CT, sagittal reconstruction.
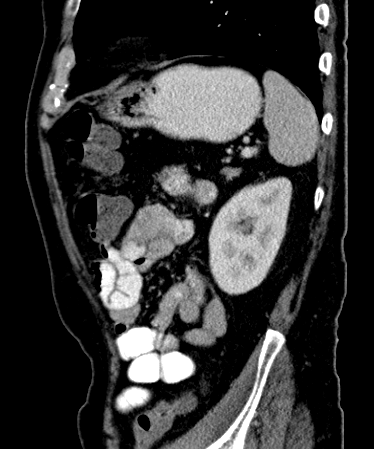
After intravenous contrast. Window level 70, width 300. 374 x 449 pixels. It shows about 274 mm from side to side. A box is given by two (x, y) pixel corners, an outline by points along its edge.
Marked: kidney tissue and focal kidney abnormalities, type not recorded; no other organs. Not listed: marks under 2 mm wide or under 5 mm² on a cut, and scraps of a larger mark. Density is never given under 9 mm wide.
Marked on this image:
Left kidney tissue: (207, 177)-(294, 297).
No focal abnormality is marked in the left kidney on this image.